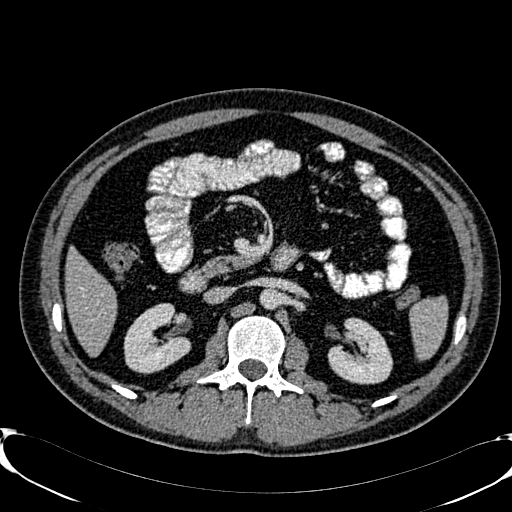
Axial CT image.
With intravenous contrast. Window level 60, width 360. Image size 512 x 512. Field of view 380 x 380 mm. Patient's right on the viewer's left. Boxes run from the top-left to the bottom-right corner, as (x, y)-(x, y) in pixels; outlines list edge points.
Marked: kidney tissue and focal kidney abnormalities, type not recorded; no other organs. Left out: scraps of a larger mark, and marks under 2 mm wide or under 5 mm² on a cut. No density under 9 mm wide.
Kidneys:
The right renal parenchyma is at (122, 302)-(191, 375), cut through its interpolar region. Left kidney tissue: (325, 316)-(395, 386).
No focal lesion is recorded in either kidney on this cut.